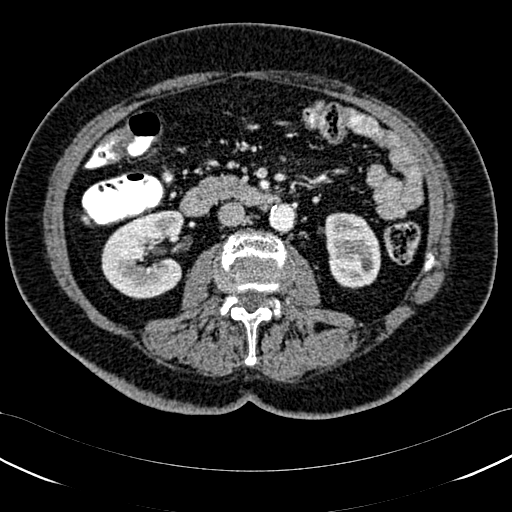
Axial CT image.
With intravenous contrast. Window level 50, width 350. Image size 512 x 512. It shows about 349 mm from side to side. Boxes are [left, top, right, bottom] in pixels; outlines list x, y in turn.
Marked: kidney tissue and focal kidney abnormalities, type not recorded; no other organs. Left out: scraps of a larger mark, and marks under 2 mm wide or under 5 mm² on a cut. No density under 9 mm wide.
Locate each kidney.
Right kidney tissue: [100, 209, 185, 300], at the level of its interpolar region. The left renal parenchyma is at [324, 211, 383, 290].
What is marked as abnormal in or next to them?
The left kidney has a focal abnormality of 10 x 10 mm, posterolateral part, at [360, 257, 375, 273]; average density 15 HU, near water density, lower than the kidney tissue beside it (about 135 HU).